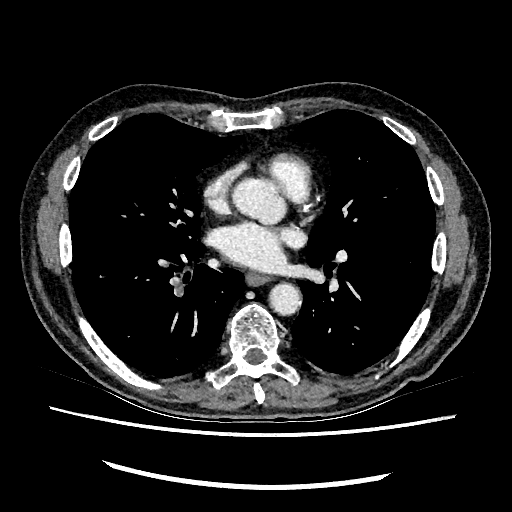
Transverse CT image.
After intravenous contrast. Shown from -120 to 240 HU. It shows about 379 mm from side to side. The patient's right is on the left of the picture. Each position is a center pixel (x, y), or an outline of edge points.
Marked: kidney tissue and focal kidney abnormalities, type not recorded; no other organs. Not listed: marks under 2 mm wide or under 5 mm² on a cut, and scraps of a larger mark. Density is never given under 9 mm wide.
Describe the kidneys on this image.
This slice is about 13 cm above the level of the kidneys and shows no kidney.